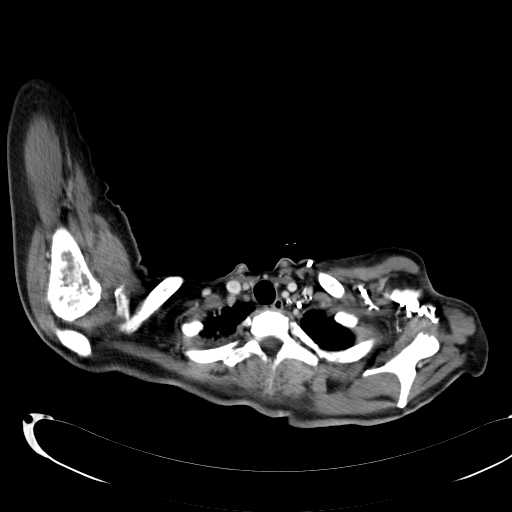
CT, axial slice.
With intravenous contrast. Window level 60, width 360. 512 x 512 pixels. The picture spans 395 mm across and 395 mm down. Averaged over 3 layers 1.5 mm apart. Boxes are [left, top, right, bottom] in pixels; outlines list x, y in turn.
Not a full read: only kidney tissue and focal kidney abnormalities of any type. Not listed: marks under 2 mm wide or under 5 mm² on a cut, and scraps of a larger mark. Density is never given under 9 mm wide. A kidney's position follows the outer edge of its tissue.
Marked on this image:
This slice is about 21 cm above the level of the kidneys and shows no kidney.